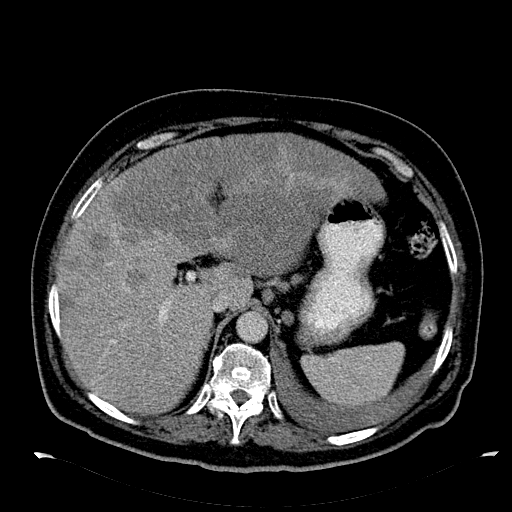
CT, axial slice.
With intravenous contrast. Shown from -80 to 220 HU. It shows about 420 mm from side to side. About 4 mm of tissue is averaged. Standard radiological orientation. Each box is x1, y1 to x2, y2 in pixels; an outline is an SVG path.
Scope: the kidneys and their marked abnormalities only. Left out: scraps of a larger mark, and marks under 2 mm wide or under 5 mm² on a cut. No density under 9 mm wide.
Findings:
No kidney is on this slice, which lies less than 3 cm above the level of the kidneys.